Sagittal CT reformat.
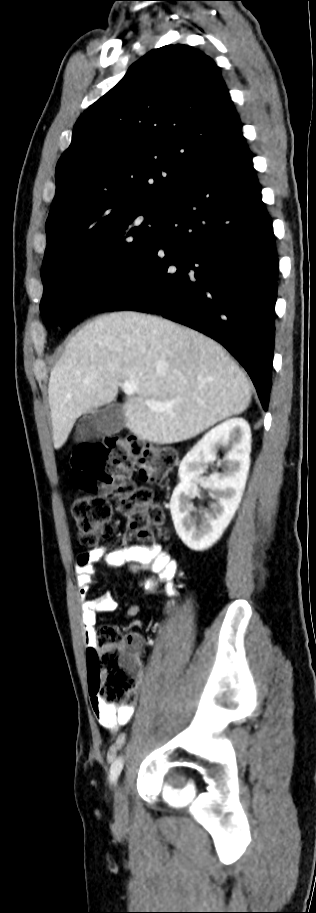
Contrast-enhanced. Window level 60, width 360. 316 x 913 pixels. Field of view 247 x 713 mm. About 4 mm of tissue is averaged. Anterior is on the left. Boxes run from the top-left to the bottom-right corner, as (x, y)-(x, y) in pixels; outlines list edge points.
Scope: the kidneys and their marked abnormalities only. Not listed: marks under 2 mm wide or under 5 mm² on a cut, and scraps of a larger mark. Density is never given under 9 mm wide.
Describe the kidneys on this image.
Right kidney tissue: (168, 415)-(254, 553).
No focal abnormality is marked in the right kidney on this image.